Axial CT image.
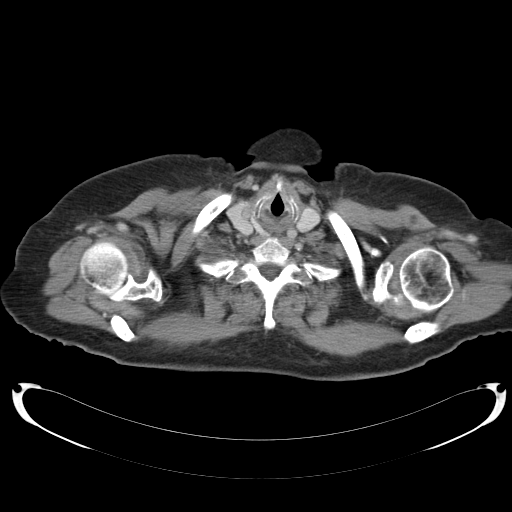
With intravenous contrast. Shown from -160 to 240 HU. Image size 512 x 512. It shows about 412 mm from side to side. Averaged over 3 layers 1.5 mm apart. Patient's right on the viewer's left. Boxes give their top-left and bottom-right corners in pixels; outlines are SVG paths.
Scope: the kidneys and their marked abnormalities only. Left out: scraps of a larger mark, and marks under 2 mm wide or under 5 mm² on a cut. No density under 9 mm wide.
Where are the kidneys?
No kidney is on this slice, which lies roughly 25 cm above the level of the kidneys.
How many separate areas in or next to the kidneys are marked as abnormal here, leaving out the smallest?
None.